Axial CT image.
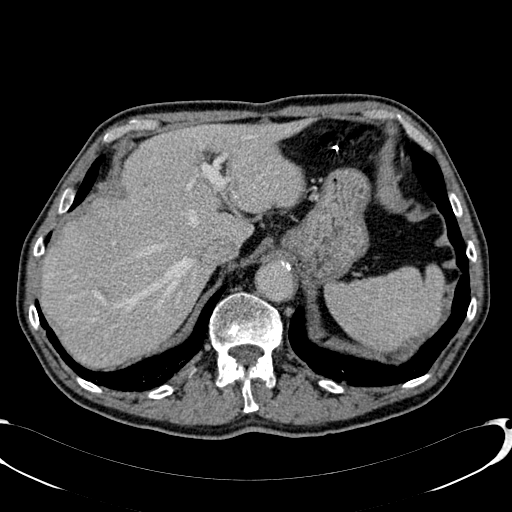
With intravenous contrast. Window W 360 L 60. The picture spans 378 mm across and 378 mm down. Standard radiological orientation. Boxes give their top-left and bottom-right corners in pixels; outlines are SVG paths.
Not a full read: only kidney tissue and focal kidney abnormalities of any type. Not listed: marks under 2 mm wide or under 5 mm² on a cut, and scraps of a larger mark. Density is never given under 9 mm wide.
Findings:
This slice is about 3 cm above the level of the kidneys and shows no kidney.